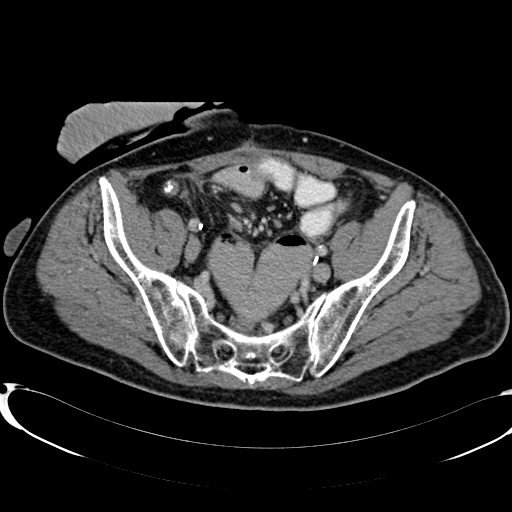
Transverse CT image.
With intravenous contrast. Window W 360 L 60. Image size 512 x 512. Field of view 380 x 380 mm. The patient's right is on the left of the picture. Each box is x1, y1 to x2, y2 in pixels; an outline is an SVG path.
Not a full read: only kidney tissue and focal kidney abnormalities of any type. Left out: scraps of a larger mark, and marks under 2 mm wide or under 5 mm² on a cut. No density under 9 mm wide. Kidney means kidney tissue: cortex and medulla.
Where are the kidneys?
No kidney is on this slice, which lies about 8 cm below the level of the kidney.
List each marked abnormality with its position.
None.